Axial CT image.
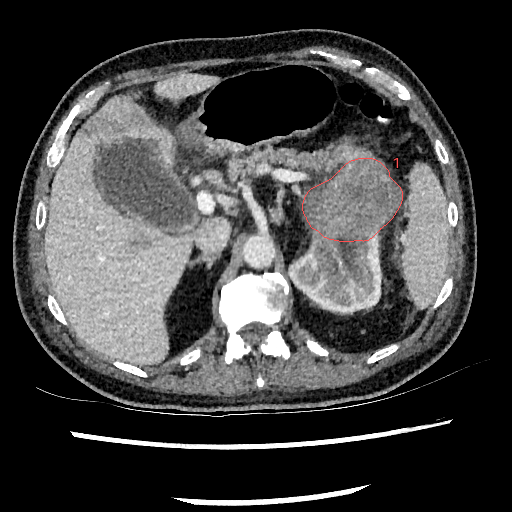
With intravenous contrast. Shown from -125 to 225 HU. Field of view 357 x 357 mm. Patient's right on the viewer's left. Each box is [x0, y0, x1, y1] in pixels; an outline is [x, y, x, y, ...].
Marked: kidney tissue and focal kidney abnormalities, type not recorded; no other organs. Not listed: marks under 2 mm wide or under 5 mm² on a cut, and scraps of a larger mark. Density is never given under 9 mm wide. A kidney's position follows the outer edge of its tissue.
The right kidney ends at about this level. Left kidney tissue: outline [313, 227, 325, 236, 340, 240, 368, 239, 380, 227, 383, 227, 380, 260, 382, 271, 381, 297, 380, 302, 378, 304, 372, 308, 357, 311, 353, 314, 337, 314, 327, 311, 314, 303, 293, 283, 290, 275, 290, 269, 292, 265, 308, 250, 313, 238].
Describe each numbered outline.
1. Focal lesion of the left kidney, anterior part, 69 x 55 mm, about 65 HU inside, close to the kidney tissue beside it (about 65 HU).